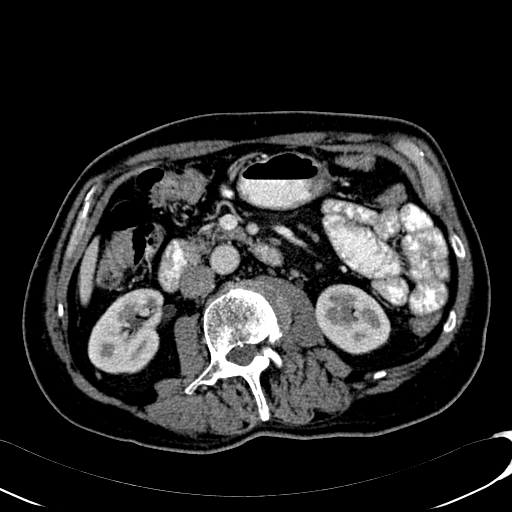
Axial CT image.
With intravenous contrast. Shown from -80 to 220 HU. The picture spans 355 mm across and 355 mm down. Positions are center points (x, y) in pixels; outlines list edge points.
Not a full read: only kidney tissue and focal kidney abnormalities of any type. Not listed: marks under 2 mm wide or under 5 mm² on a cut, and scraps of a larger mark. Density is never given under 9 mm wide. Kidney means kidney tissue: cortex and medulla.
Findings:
Right kidney tissue: outline (139, 290) (157, 292) (161, 296) (161, 306) (155, 315) (149, 313) (135, 314) (130, 319) (126, 327) (126, 333) (128, 335) (136, 335) (144, 327) (152, 324) (159, 332) (159, 343) (155, 352) (146, 364) (139, 370) (131, 372) (111, 372) (97, 367) (93, 364) (92, 361) (91, 362) (88, 351) (88, 343) (93, 328) (102, 316) (122, 297), cut through its mid portion. Left kidney tissue: outline (343, 284) (352, 285) (364, 290) (379, 305) (384, 313) (388, 326) (390, 322) (389, 334) (387, 339) (381, 344) (368, 351) (352, 353) (339, 347) (324, 334) (319, 325) (316, 313) (316, 303) (321, 293) (331, 286), cut through its lower pole.
No focal abnormality is marked in either kidney on this image.